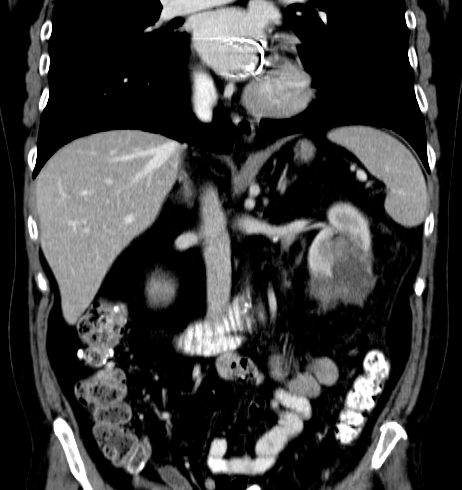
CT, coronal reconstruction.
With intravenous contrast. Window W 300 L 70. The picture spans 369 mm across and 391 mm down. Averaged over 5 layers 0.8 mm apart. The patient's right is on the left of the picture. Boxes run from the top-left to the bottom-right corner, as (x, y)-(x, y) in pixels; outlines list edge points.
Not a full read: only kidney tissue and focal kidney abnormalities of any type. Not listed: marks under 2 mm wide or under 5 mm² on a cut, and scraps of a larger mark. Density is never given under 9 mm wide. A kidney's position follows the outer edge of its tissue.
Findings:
The right renal parenchyma is at (148, 278)-(175, 304). Left kidney tissue: outline (337, 203) (348, 203) (354, 206) (364, 216) (367, 221) (370, 232) (371, 250) (351, 248) (347, 250) (338, 250) (332, 252) (331, 253) (334, 259) (333, 260) (335, 266) (331, 270) (334, 274) (332, 276) (319, 275) (317, 273) (312, 274) (310, 272) (308, 261) (310, 248) (321, 229) (328, 225) (329, 210) (333, 205).
Focal lesion of the left kidney, lateral part, 59 mm, outline (350, 248) (371, 250) (372, 286) (364, 296) (363, 300) (355, 302) (338, 301) (330, 307) (324, 307) (312, 296) (309, 291) (307, 282) (310, 278) (309, 276) (313, 273) (331, 276) (334, 273) (331, 269) (335, 265) (333, 260) (334, 259) (331, 252) (337, 250) (346, 250); mean about 40 HU, lower than the kidney tissue beside it (about 90 HU).
No focal lesion is recorded in the right kidney on this cut.